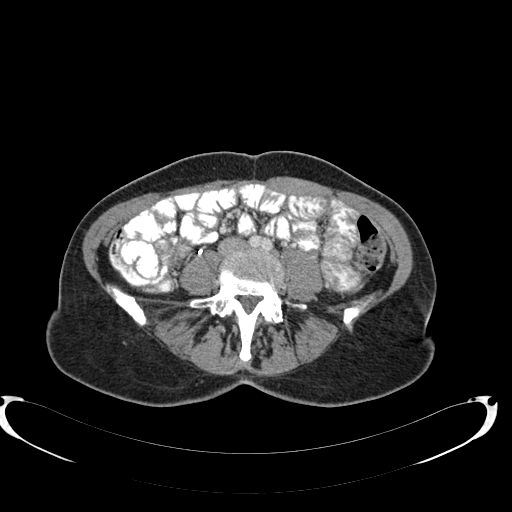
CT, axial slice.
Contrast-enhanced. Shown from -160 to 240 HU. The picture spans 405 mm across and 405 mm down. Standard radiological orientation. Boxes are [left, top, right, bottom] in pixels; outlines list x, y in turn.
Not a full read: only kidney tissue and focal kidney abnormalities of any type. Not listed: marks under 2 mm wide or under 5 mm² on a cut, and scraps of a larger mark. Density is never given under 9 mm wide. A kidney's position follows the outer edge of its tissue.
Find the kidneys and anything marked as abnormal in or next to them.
No kidney is on this slice, which lies about 3 cm below the level of the kidney.